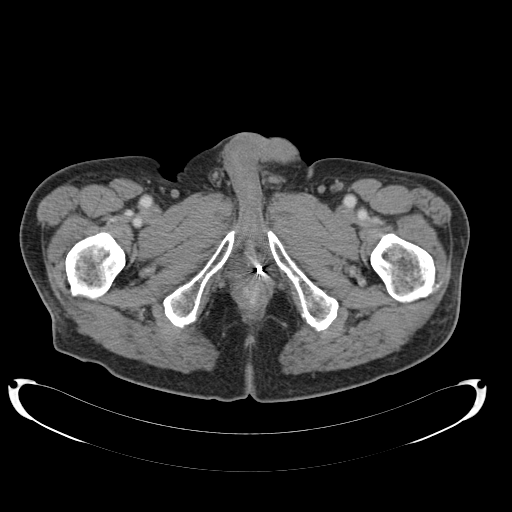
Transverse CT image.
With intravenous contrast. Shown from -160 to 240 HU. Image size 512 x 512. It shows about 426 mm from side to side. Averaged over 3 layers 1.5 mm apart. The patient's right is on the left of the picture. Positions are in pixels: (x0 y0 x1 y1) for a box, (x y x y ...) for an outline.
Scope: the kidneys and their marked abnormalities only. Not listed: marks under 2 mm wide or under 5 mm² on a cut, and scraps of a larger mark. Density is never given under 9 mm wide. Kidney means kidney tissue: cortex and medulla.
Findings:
The slice lies below the level of the kidneys, by about 21 cm; no kidney tissue is cut.